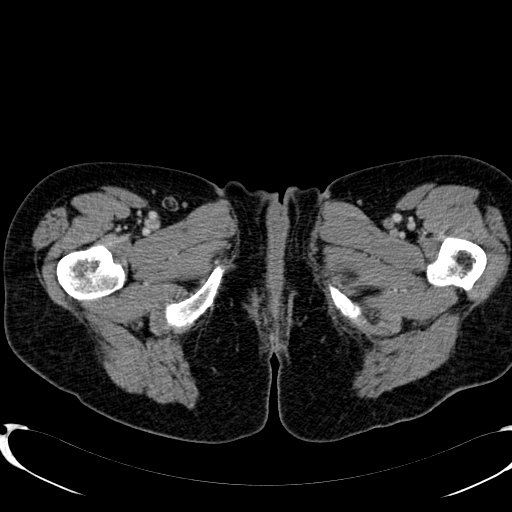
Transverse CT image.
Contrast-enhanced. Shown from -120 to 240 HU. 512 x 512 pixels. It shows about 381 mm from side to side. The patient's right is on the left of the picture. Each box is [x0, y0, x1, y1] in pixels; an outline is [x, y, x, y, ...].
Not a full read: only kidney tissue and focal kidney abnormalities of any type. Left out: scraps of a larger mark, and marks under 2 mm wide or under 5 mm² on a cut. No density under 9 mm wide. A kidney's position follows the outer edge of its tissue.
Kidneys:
The slice lies below the level of the kidneys, by about 22 cm; no kidney tissue is cut.